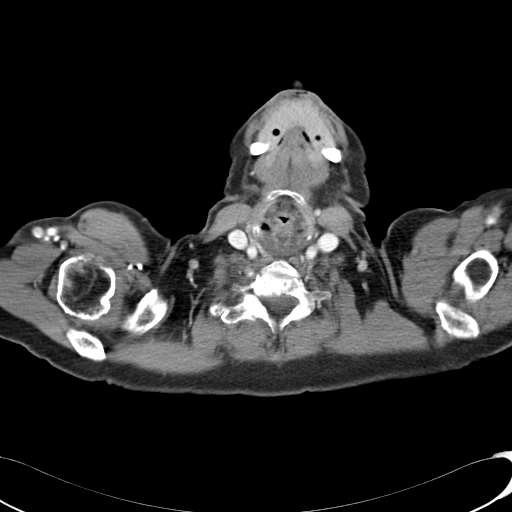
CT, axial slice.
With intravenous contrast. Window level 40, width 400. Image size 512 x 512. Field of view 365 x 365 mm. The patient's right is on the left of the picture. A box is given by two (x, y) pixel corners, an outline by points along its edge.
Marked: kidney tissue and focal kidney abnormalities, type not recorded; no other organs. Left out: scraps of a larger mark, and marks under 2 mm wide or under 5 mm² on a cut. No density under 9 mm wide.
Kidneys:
The slice lies above the level of the kidneys, by about 26 cm; no kidney tissue is cut.